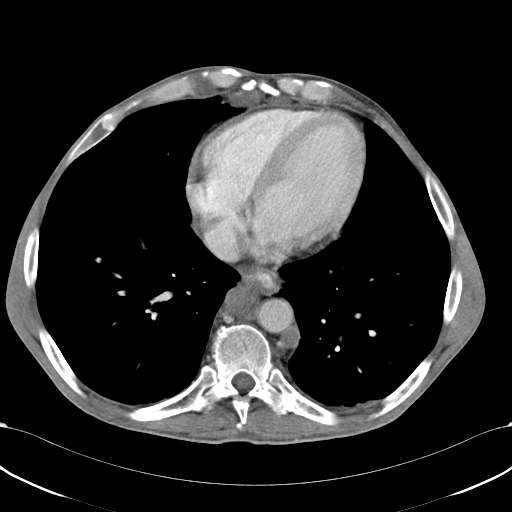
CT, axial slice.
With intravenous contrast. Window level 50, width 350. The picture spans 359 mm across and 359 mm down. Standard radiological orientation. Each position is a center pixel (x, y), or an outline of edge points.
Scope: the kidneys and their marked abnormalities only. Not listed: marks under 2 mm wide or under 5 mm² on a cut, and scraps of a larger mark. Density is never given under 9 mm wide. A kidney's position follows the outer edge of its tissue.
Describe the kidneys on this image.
No kidney is on this slice, which lies about 12 cm above the level of the kidney.